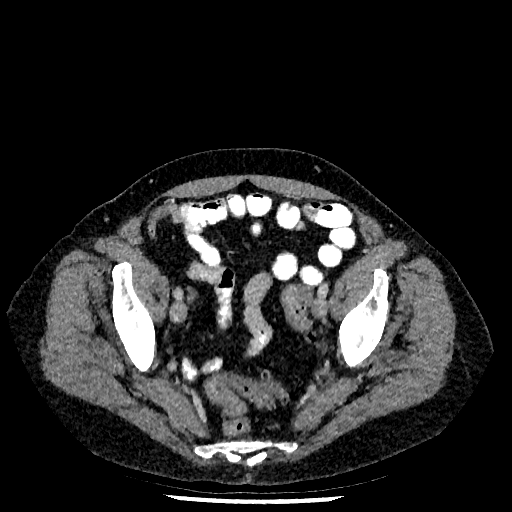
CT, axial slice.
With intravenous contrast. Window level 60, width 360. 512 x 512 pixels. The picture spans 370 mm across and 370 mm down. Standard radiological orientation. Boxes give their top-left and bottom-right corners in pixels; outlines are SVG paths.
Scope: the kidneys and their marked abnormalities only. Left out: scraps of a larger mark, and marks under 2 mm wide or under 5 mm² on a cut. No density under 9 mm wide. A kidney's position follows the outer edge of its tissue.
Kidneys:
No kidney is on this slice, which lies roughly 10 cm below the level of the kidneys.